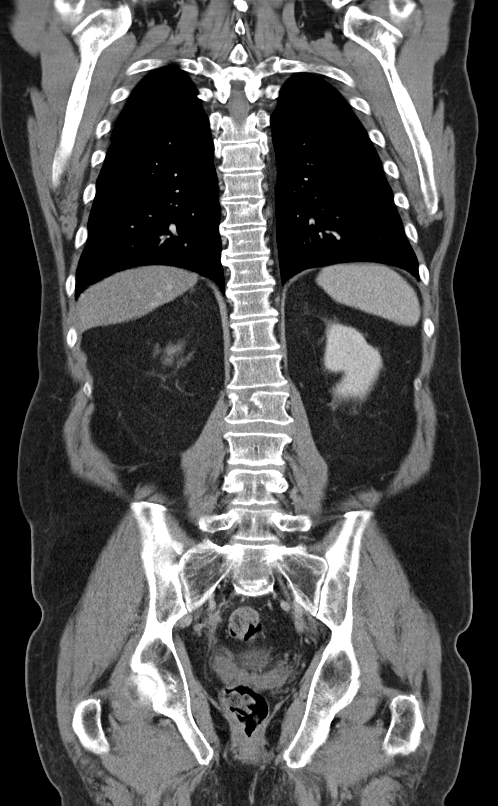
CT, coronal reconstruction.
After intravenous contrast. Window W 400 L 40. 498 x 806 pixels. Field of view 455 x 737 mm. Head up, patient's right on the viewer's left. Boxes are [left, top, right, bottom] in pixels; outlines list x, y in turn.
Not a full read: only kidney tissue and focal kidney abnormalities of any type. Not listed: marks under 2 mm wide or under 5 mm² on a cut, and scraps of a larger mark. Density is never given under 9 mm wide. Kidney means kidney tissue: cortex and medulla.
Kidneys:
The right kidney is not seen on this cut. Left kidney tissue: [322, 322, 384, 401].
The left kidney shows no marked abnormality here.